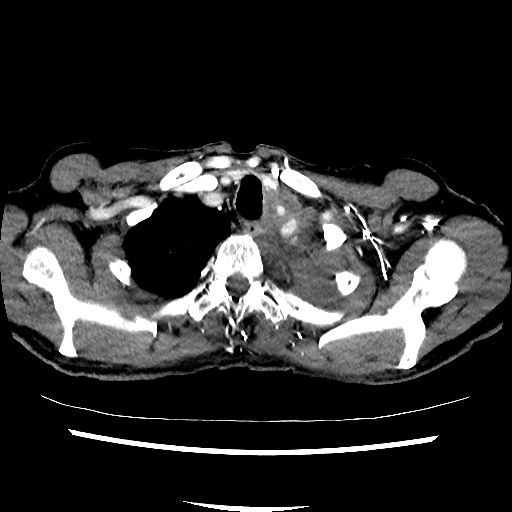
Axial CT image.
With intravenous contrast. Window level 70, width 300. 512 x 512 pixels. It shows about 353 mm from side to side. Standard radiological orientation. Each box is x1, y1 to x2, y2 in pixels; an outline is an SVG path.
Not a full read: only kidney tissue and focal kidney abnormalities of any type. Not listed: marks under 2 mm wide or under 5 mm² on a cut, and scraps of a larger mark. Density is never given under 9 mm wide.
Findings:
This slice is roughly 22 cm above the level of the kidneys and shows no kidney.